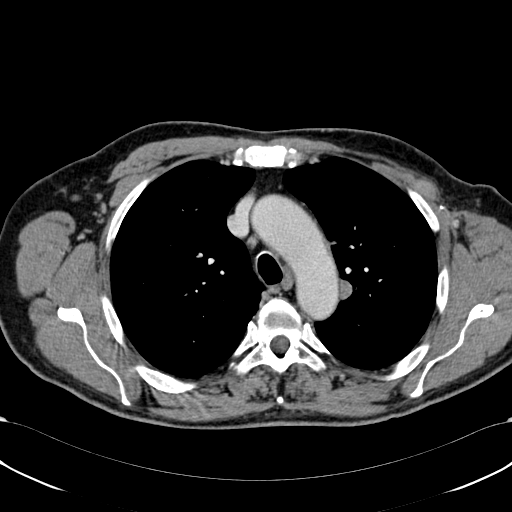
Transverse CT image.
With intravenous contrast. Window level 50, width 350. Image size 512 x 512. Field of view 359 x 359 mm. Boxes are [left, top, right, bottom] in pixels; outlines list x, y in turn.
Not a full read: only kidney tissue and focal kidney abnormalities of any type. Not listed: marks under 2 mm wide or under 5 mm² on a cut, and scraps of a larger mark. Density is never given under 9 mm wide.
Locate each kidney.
No kidney is on this slice, which lies about 21 cm above the level of the kidneys.
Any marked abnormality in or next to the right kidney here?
No.
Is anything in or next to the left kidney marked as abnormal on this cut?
No.